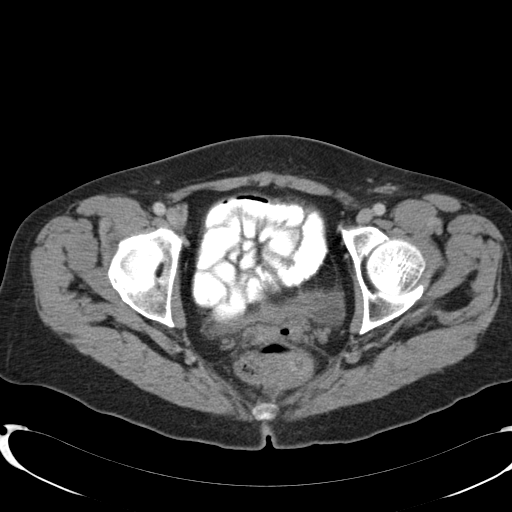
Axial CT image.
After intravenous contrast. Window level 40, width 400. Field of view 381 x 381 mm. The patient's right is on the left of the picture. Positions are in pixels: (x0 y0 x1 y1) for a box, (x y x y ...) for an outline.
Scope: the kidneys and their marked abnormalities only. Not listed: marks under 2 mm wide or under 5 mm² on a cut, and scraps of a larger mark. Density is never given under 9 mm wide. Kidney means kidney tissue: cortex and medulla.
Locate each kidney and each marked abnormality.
No kidney is on this slice, which lies roughly 14 cm below the level of the kidneys.